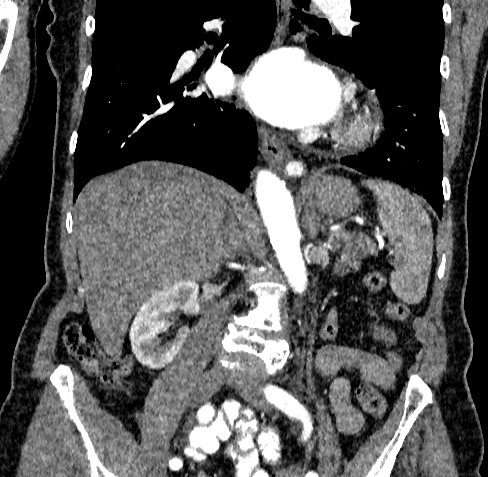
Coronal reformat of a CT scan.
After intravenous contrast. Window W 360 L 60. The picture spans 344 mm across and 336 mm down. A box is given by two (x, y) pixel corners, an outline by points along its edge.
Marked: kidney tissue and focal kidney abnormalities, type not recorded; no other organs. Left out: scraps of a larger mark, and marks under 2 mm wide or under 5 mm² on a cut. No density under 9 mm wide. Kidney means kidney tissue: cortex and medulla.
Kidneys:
Right kidney tissue: outline (180, 283) (197, 284) (197, 292) (200, 299) (199, 309) (196, 313) (179, 314) (171, 318) (171, 319) (174, 323) (158, 336) (159, 337) (166, 337) (160, 344) (162, 346) (166, 341) (174, 339) (176, 337) (177, 332) (183, 326) (187, 326) (189, 334) (181, 348) (177, 351) (174, 359) (169, 361) (164, 367) (154, 369) (150, 368) (136, 359) (136, 354) (132, 346) (130, 326) (136, 318) (143, 303) (149, 300) (155, 294) (159, 293) (164, 288). The left kidney is not seen on this cut.
No focal abnormality is marked in the right kidney on this image.